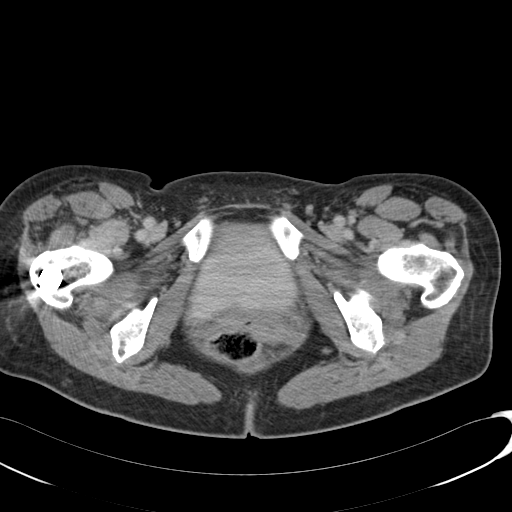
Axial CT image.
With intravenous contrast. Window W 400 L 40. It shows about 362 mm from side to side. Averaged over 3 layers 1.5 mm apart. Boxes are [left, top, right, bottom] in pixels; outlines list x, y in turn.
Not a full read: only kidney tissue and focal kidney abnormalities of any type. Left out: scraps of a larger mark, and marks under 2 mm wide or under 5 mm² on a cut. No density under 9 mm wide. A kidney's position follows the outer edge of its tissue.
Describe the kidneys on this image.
The slice lies below the level of the kidneys, by roughly 21 cm; no kidney tissue is cut.